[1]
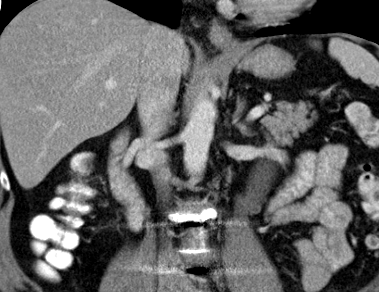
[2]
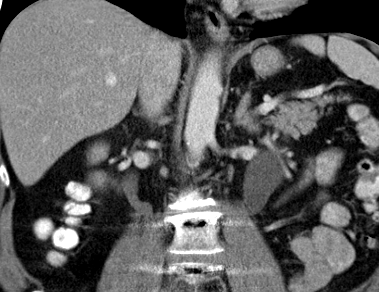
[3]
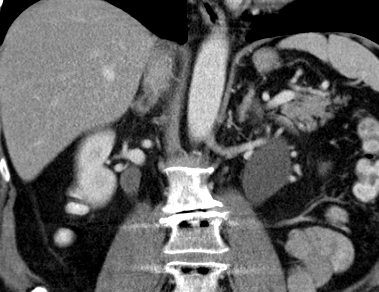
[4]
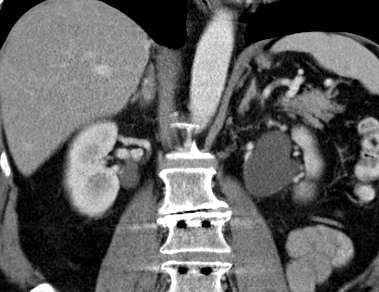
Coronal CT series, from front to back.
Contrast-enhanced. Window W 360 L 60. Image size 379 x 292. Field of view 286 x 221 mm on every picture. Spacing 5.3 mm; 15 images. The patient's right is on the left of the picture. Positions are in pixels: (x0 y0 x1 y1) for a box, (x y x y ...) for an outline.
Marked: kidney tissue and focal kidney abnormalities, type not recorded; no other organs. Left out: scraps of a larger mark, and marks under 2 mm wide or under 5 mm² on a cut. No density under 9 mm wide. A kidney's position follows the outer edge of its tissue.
Right kidney: first seen on image 2. The left kidney comes into view on image 4. Image 3: right kidney (74 129 118 207). No abnormality is marked on images 1 to 4.
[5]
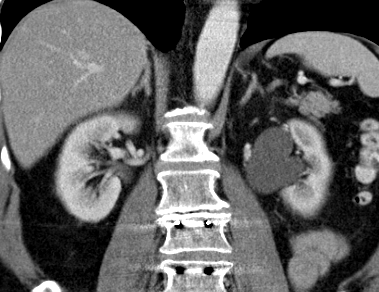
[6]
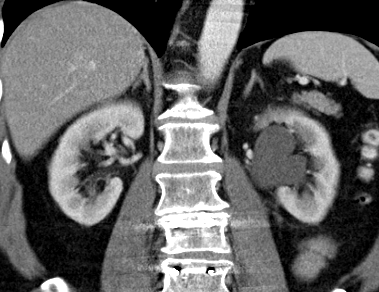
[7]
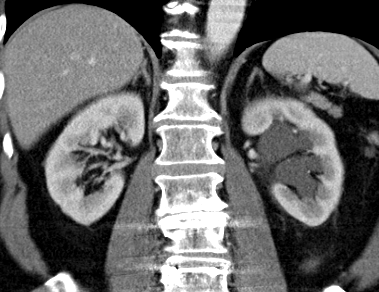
Image 7: right kidney (42 91 147 227) and left kidney (240 96 345 230). No abnormality is marked on images 5 to 7.
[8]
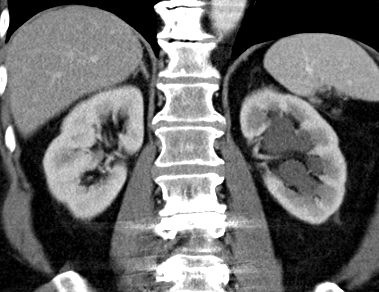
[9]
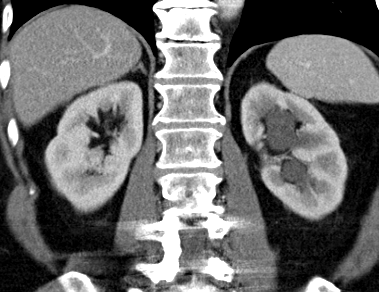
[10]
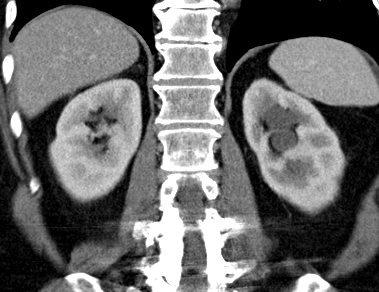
Image 8: right kidney (40 84 146 220) and left kidney (238 86 348 227).
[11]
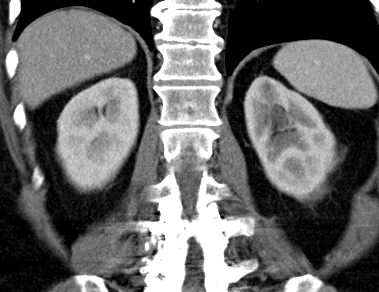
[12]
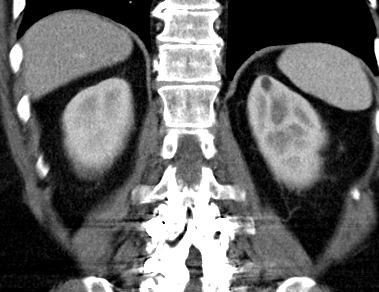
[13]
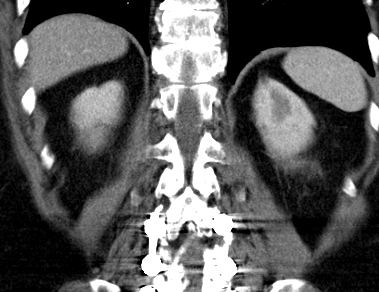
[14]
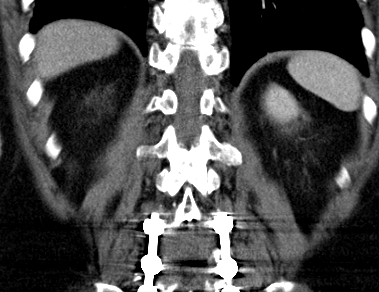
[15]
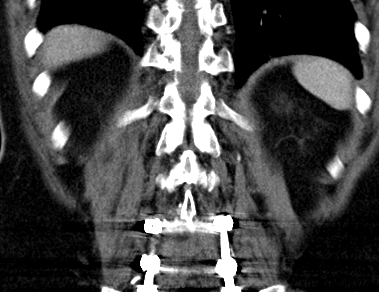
Image 11: right kidney (55 75 140 191) and left kidney (243 74 339 202). 1.1 x 0.9 cm abnormality of the left kidney, upper pole, on images 11 to 12, widest on image 12 at (259 76 274 92). Right kidney: last seen on image 13. The left kidney ends on image 14.
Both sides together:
The right kidney measures about 12 cm from pole to pole (tissue volume about 180 mL), with no marked abnormalities.
The left kidney measures about 12.5 cm from pole to pole (tissue volume about 150 mL), with one marked abnormality.